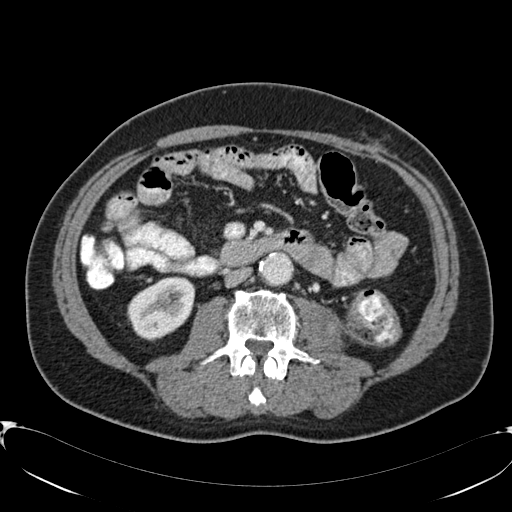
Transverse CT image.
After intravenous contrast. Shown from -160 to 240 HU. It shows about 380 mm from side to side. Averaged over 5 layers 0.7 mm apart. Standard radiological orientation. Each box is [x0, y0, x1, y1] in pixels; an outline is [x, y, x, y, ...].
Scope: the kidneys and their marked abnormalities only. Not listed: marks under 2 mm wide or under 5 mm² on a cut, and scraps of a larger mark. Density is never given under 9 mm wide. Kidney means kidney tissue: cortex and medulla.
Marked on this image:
Right kidney tissue: [128, 276, 196, 340], at the level of its lower pole. No left kidney on this image.
No focal abnormality is marked in the right kidney on this image.